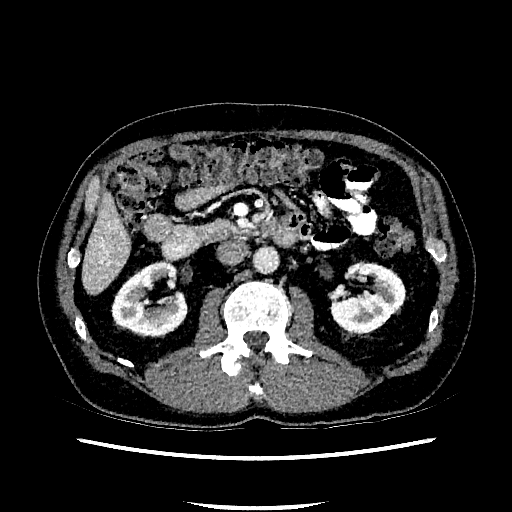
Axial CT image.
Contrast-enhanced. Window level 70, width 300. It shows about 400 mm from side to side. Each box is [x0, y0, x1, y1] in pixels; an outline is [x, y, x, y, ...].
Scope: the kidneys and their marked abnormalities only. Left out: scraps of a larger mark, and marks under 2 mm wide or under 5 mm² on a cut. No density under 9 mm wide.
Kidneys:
Right kidney [110, 260, 189, 339]. Left kidney [330, 260, 408, 335], cut through its middle third.
No abnormality is recorded in either kidney on this cut.